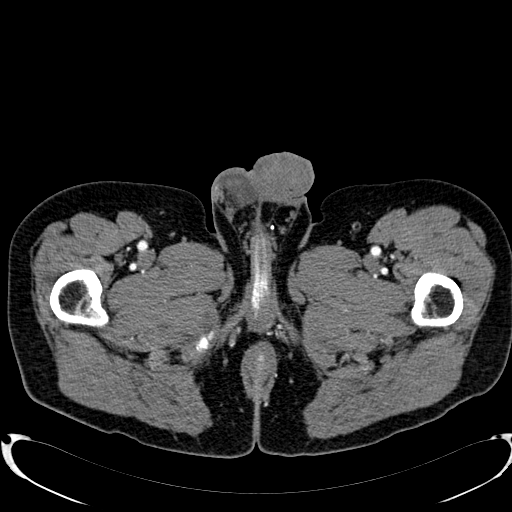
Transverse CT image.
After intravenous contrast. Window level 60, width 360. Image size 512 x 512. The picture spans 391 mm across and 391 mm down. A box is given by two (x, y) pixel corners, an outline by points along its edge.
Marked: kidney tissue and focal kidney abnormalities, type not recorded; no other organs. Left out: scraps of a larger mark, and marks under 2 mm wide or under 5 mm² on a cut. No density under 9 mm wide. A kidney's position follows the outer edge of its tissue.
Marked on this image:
This slice is about 24 cm below the level of the kidney and shows no kidney.